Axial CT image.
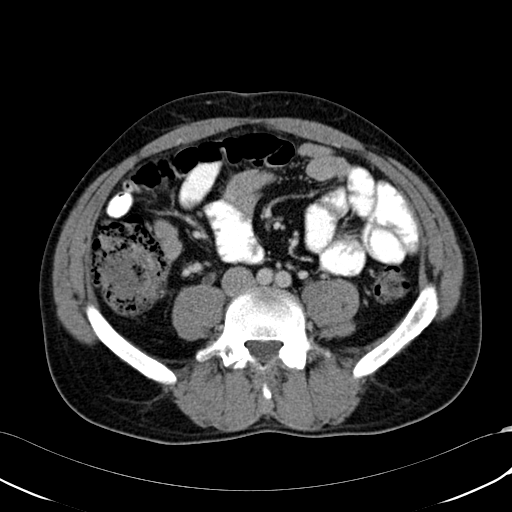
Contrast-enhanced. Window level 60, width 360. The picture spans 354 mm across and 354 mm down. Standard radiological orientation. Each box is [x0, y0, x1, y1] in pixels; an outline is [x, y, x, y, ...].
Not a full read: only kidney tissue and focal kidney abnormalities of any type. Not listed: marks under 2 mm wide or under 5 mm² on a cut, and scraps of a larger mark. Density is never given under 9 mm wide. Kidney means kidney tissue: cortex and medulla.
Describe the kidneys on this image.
No kidney is on this slice, which lies less than 3 cm below the level of the kidneys.